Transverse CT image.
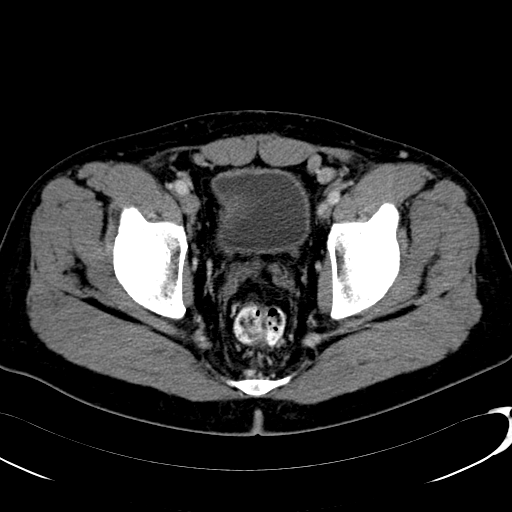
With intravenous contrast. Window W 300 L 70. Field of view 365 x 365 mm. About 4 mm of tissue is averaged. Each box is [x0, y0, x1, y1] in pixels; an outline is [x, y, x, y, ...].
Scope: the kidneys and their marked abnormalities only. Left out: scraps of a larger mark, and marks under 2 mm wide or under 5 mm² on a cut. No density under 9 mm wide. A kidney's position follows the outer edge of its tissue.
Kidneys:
The slice lies below the level of the kidneys, by roughly 17 cm; no kidney tissue is cut.